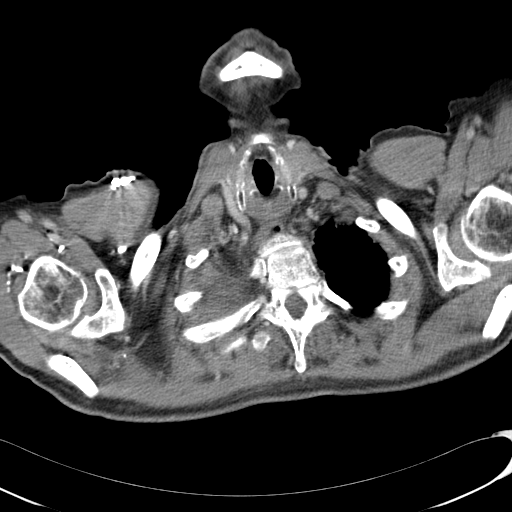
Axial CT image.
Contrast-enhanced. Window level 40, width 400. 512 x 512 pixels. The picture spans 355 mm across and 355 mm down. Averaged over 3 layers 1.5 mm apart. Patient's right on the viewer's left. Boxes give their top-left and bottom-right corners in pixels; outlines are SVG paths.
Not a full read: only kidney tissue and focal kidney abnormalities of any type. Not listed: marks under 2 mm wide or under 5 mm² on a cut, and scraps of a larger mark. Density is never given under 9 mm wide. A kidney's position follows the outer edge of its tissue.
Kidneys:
No kidney is on this slice, which lies roughly 25 cm above the level of the kidneys.